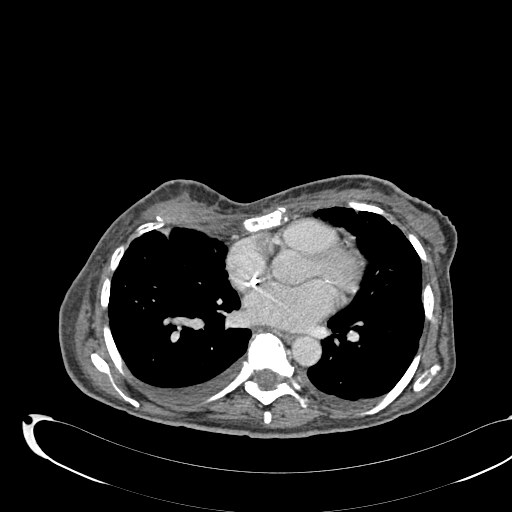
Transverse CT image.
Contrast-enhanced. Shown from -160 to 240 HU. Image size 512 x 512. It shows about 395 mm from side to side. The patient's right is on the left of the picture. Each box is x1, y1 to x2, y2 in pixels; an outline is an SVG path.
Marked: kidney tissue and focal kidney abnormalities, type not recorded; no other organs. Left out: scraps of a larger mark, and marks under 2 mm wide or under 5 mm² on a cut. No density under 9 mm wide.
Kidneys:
No kidney is on this slice, which lies roughly 9 cm above the level of the kidneys.